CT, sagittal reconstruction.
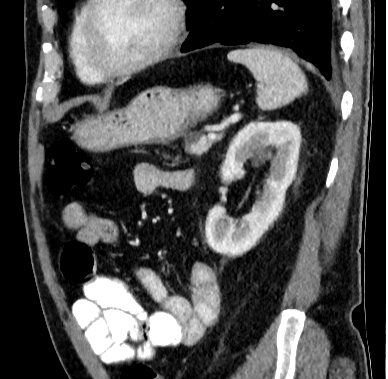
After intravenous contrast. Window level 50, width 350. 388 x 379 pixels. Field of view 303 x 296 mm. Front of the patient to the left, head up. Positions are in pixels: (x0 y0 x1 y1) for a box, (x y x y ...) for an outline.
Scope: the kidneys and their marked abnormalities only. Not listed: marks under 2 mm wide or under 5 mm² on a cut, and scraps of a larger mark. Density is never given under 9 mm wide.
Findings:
Left kidney (203 118 304 259).
No focal abnormality is marked in the left kidney on this image.